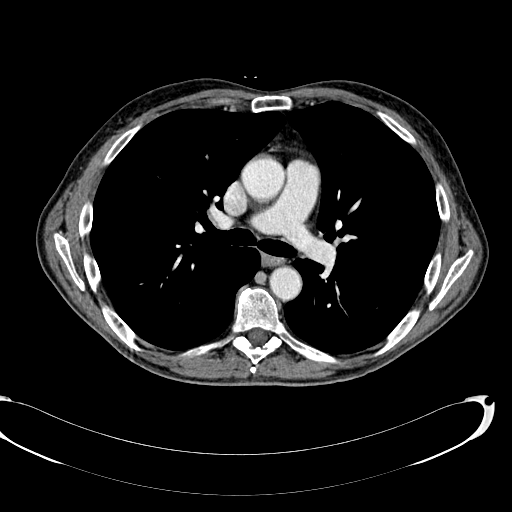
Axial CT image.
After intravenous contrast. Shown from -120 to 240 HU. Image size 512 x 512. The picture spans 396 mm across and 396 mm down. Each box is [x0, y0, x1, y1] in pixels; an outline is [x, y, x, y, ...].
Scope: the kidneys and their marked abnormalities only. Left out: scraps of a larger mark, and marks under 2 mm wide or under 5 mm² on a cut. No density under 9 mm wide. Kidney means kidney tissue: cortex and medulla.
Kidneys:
The slice lies above the level of the kidney, by about 14 cm; no kidney tissue is cut.